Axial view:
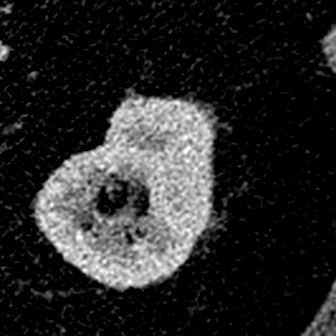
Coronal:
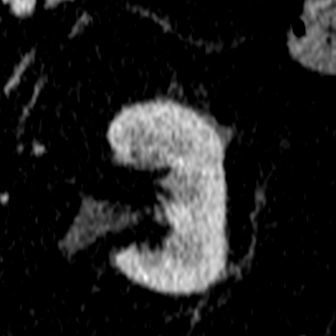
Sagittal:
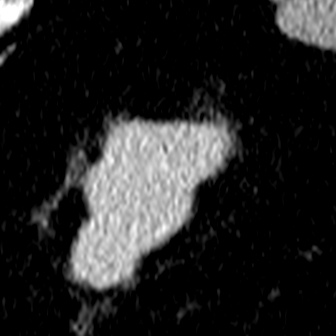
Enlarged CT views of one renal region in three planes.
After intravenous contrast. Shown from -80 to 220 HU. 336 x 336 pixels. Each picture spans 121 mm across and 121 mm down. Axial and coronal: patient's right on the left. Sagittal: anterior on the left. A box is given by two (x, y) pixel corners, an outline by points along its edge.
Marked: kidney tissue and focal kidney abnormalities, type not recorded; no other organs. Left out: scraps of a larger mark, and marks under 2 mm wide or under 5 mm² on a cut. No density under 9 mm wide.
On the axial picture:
Left kidney tissue: outline (134, 97) (191, 99) (204, 104) (210, 110) (213, 117) (213, 128) (215, 130) (215, 210) (213, 212) (210, 228) (198, 242) (184, 266) (166, 279) (156, 284) (151, 284) (143, 289) (117, 289) (92, 279) (81, 266) (74, 261) (71, 261) (56, 246) (55, 242) (35, 220) (35, 197) (38, 191) (60, 169) (61, 165) (71, 155) (74, 155) (77, 152) (84, 152) (86, 150) (94, 150) (97, 147) (102, 147) (106, 143) (106, 138) (111, 130) (111, 118) (114, 115) (116, 108) (127, 99) (132, 99).
The left kidney shows no marked abnormality here.
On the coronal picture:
Left kidney tissue: outline (151, 101) (178, 105) (208, 121) (211, 121) (226, 144) (223, 159) (223, 174) (225, 178) (225, 211) (227, 216) (225, 224) (225, 239) (227, 242) (228, 257) (225, 261) (225, 266) (219, 281) (204, 292) (197, 292) (191, 295) (152, 292) (131, 280) (120, 271) (114, 263) (114, 256) (118, 252) (124, 250) (136, 250) (147, 255) (158, 254) (170, 242) (172, 237) (165, 218) (174, 198) (174, 189) (164, 165) (157, 158) (150, 155) (118, 154) (112, 150) (109, 145) (109, 130) (113, 121) (120, 113) (129, 106).
No focal abnormality is marked in the left kidney on this image.
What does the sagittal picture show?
Left kidney tissue: outline (134, 120) (209, 120) (217, 122) (228, 131) (230, 135) (230, 145) (216, 165) (214, 171) (203, 183) (200, 194) (191, 209) (190, 219) (170, 238) (159, 246) (151, 249) (145, 257) (134, 266) (122, 284) (111, 288) (89, 288) (76, 283) (70, 269) (71, 258) (75, 249) (72, 244) (80, 237) (86, 223) (87, 180) (91, 169) (99, 156) (102, 143) (109, 127) (116, 122) (128, 122).
No focal abnormality is marked in the left kidney on this image.